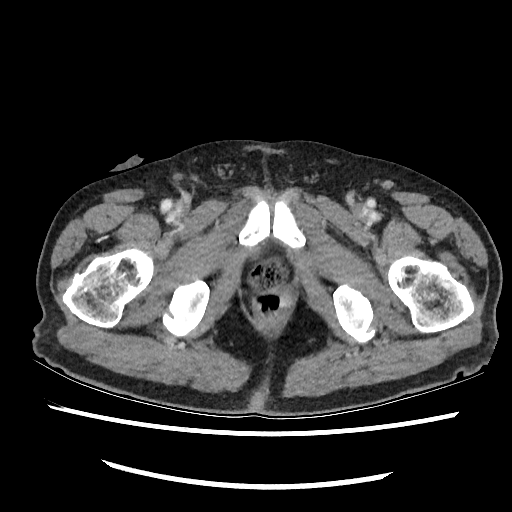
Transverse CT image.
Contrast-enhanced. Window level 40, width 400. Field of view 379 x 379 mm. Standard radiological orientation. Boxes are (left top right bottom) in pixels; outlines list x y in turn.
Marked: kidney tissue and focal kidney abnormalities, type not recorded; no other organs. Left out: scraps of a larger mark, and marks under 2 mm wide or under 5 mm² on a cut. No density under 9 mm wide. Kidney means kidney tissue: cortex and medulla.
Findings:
The slice lies below the level of the kidneys, by roughly 21 cm; no kidney tissue is cut.